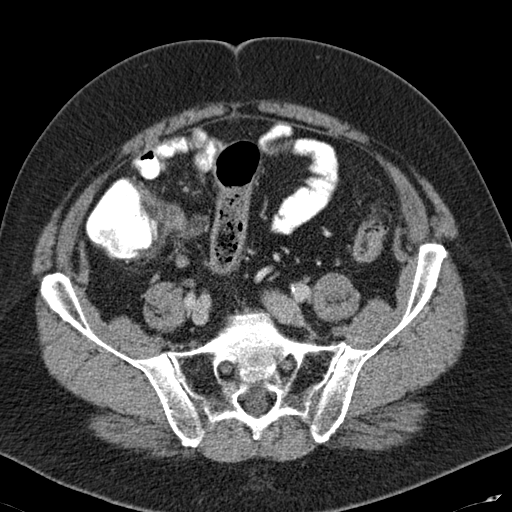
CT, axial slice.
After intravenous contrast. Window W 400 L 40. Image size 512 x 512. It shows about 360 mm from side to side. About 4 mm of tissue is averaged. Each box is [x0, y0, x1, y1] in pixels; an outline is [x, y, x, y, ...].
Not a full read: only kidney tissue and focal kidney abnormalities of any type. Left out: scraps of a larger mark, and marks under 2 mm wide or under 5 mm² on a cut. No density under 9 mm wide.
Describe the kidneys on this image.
No kidney is on this slice, which lies roughly 8 cm below the level of the kidneys.